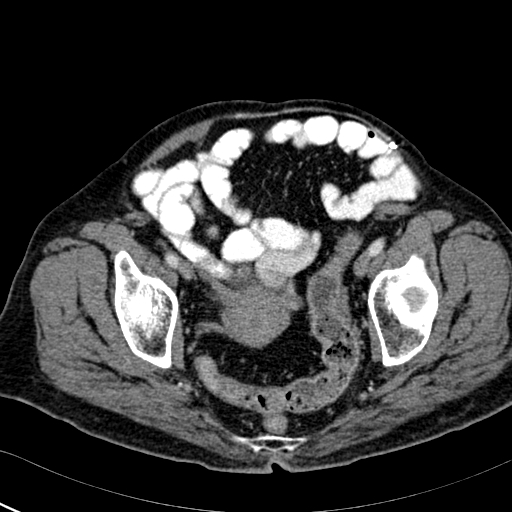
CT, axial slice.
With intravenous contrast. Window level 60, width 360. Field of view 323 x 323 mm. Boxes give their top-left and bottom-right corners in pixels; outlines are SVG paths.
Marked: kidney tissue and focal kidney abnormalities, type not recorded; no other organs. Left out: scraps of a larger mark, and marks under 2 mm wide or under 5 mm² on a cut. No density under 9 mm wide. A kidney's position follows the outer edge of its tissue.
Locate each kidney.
No kidney is on this slice, which lies roughly 13 cm below the level of the kidneys.
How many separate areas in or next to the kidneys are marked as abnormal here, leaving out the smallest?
None.